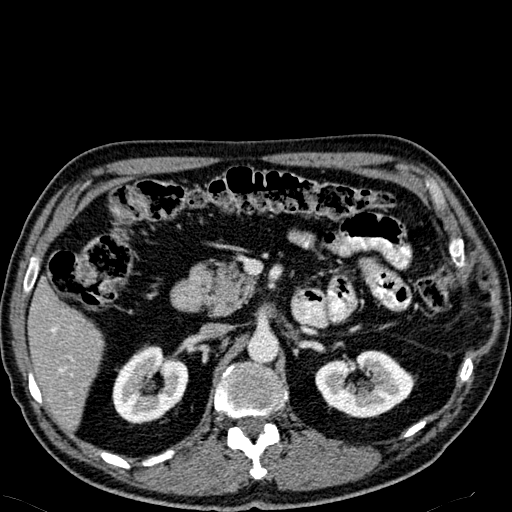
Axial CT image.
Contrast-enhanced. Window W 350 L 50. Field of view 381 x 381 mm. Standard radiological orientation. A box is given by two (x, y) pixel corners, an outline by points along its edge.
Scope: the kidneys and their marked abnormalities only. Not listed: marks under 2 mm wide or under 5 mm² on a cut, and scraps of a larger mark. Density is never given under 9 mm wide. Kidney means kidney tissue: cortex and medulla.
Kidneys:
Right kidney tissue: outline (148, 348) (160, 348) (161, 352) (163, 353) (164, 363) (167, 363) (168, 361) (180, 361) (182, 364) (184, 364) (188, 370) (187, 387) (185, 388) (184, 395) (181, 397) (179, 402) (171, 409) (166, 411) (159, 418) (154, 419) (153, 421) (145, 422) (126, 421) (118, 413) (116, 405) (114, 404) (114, 386) (116, 385) (118, 375) (120, 374) (122, 368) (137, 353) (144, 351). Left kidney tissue: outline (367, 351) (382, 352) (385, 355) (390, 356) (399, 364) (399, 366) (403, 370) (406, 371) (413, 378) (413, 388) (411, 389) (411, 392) (406, 399) (396, 404) (392, 409) (387, 411) (386, 413) (377, 415) (376, 417) (353, 417) (352, 415) (337, 410) (335, 407) (332, 407) (330, 404) (328, 404) (327, 401) (324, 399) (323, 395) (318, 390) (316, 384) (316, 375) (318, 370) (325, 364) (331, 363) (332, 361) (345, 361) (350, 367) (350, 372) (347, 378) (345, 379) (345, 387) (356, 395) (360, 392) (371, 391) (374, 389) (374, 376) (370, 372) (369, 372) (368, 374) (365, 371) (361, 370) (356, 361) (357, 356) (360, 353).
No focal lesion is recorded in either kidney on this cut.